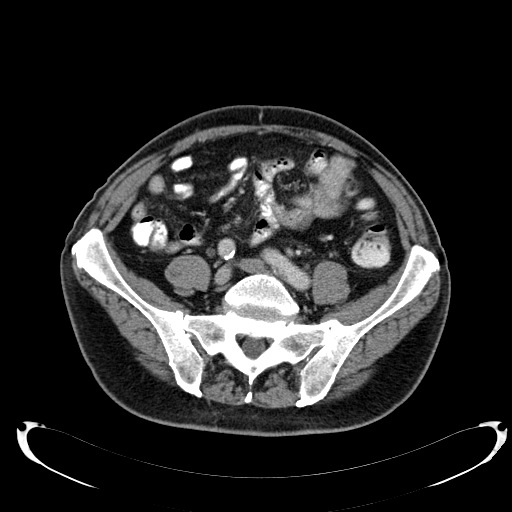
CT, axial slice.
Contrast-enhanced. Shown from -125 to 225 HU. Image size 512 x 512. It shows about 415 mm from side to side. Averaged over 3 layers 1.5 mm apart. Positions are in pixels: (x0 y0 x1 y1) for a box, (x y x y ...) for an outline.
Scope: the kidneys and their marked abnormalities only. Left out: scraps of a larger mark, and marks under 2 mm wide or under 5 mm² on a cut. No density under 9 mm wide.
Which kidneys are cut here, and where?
The slice lies below the level of the kidneys, by about 5 cm; no kidney tissue is cut.
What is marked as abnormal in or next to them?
None.